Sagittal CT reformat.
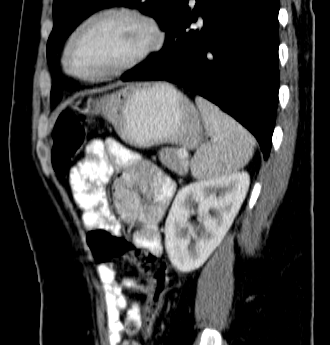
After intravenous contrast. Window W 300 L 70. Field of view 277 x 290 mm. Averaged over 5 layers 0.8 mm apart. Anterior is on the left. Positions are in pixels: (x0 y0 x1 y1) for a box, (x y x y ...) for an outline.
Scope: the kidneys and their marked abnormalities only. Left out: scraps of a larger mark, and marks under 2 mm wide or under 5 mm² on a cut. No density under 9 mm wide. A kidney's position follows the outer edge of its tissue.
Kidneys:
Left kidney tissue: (163 169 252 276).
No focal abnormality is marked in the left kidney on this image.